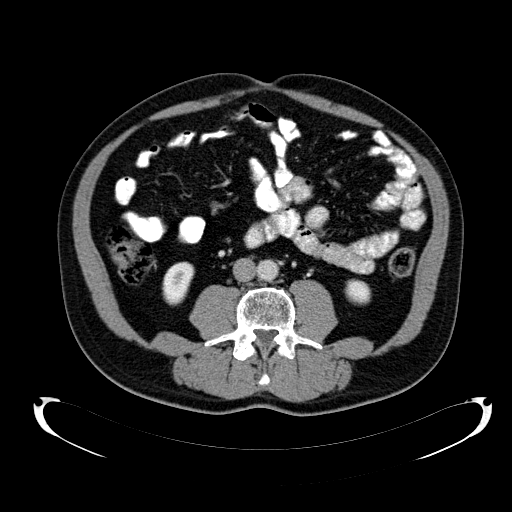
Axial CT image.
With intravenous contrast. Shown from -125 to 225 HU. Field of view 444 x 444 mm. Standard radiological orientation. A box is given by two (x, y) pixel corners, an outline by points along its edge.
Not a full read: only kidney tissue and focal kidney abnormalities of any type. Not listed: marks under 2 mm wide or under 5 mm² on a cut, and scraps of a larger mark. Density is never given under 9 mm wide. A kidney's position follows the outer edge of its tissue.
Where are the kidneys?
The right renal parenchyma is at (161, 260)-(196, 306), cut through its lower third. The left renal parenchyma is at (344, 278)-(373, 305); the slice crosses its lower third.
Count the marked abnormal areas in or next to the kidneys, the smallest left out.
None.
No abnormality is recorded in either kidney on this cut.